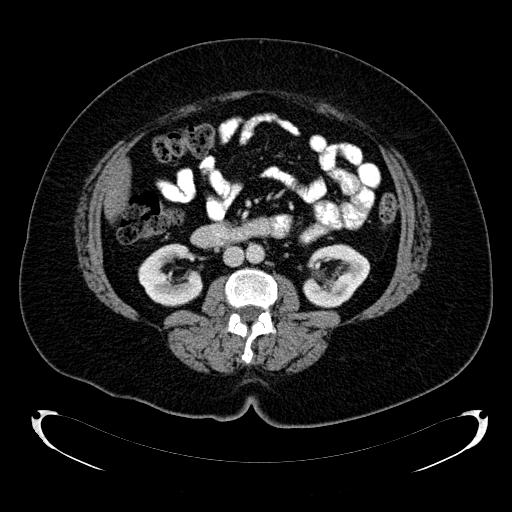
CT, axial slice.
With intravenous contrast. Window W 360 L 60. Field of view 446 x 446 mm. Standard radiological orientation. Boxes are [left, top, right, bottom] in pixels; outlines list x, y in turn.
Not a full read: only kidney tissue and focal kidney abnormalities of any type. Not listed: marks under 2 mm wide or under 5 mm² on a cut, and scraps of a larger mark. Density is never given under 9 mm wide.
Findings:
Right kidney tissue: outline [170, 245, 180, 245, 186, 247, 187, 255, 174, 257, 162, 267, 162, 272, 165, 274, 166, 278, 169, 280, 171, 279, 174, 284, 182, 284, 183, 282, 188, 280, 187, 277, 189, 274, 195, 272, 199, 274, 201, 280, 202, 288, 200, 294, 193, 300, 185, 304, 168, 305, 154, 301, 147, 294, 146, 289, 141, 285, 139, 278, 140, 267, 145, 262, 146, 259, 155, 253, 157, 250]; the slice crosses its middle third. Left kidney tissue: outline [335, 245, 349, 246, 364, 256, 370, 263, 369, 276, 362, 283, 362, 285, 360, 285, 357, 288, 349, 300, 344, 302, 339, 307, 320, 307, 319, 305, 312, 303, 305, 295, 305, 282, 308, 280, 313, 280, 322, 288, 328, 290, 336, 283, 336, 281, 344, 273, 347, 272, 349, 265, 341, 261, 340, 259, 334, 259, 331, 257, 318, 259, 316, 260, 319, 261, 316, 263, 310, 263, 310, 258, 317, 250].
No focal abnormality is marked in the right kidney on this image.